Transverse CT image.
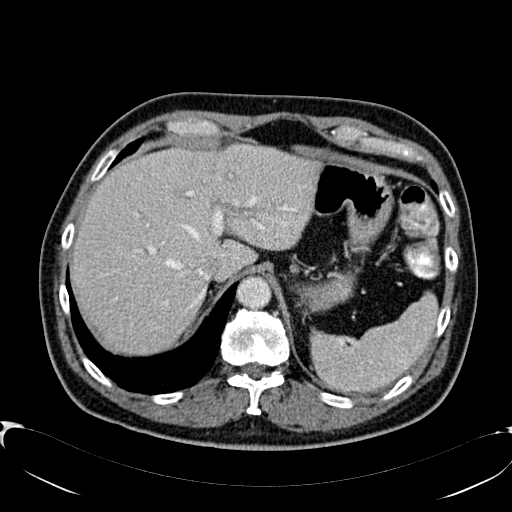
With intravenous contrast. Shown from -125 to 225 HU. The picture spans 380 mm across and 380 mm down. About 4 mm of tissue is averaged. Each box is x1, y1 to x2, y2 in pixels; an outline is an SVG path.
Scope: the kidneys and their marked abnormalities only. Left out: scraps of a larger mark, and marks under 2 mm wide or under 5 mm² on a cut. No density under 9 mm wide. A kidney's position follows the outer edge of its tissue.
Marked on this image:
No kidney is on this slice, which lies less than 3 cm above the level of the kidney.